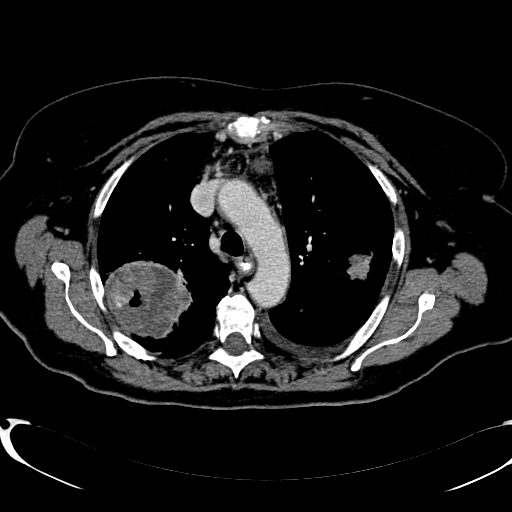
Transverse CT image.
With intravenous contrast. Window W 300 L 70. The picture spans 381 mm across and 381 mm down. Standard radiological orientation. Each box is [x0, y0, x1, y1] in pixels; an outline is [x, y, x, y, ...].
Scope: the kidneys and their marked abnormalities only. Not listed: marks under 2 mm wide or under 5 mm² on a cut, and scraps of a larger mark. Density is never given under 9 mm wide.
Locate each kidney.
This slice is about 18 cm above the level of the kidneys and shows no kidney.
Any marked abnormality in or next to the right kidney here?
No.
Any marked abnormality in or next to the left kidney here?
No.